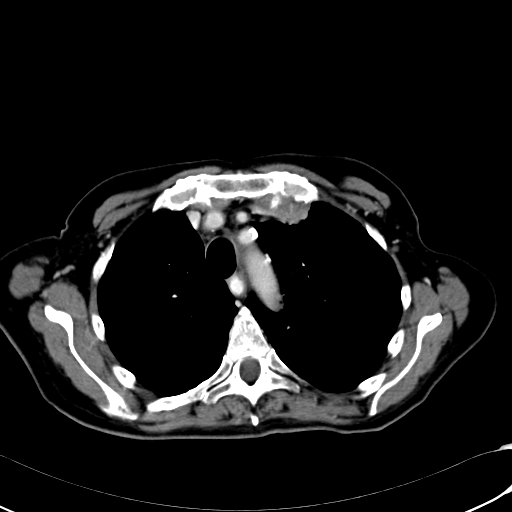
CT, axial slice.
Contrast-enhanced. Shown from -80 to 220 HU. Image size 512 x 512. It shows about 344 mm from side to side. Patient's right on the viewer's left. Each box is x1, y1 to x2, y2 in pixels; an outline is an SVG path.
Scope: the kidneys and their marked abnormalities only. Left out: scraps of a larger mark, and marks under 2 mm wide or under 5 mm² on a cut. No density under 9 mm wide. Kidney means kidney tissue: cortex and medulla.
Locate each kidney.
This slice is roughly 18 cm above the level of the kidneys and shows no kidney.
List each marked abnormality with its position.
None.